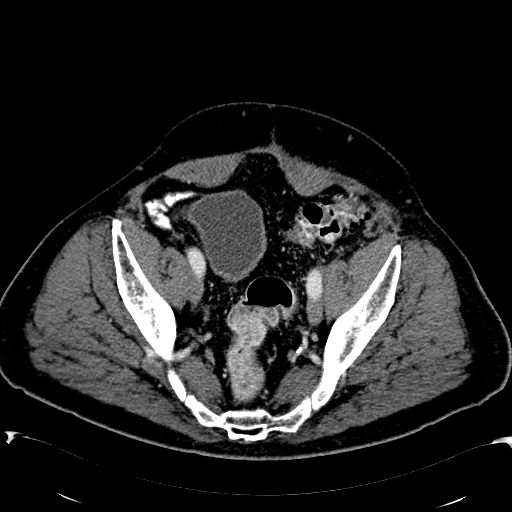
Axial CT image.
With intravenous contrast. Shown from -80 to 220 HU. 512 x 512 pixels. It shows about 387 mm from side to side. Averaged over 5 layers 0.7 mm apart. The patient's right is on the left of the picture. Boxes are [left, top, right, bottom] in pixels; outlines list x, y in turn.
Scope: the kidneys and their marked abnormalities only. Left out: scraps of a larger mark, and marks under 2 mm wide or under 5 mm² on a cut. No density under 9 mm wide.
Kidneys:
The slice lies below the level of the kidneys, by roughly 12 cm; no kidney tissue is cut.